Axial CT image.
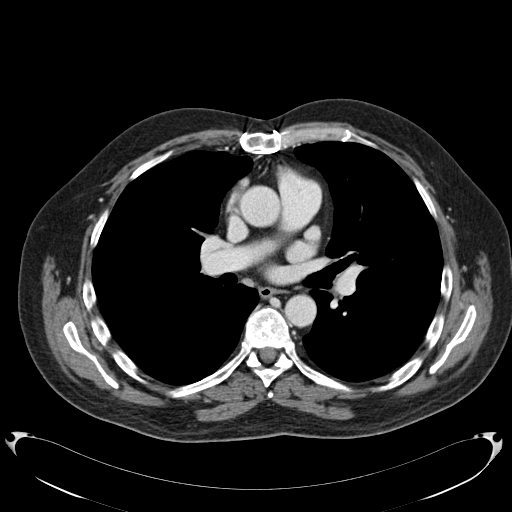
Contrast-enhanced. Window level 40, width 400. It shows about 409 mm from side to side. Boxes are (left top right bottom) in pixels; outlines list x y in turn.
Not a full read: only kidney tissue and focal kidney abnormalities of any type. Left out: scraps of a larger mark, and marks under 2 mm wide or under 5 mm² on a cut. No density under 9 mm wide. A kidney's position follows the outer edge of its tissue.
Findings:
The slice lies above the level of the kidneys, by roughly 12 cm; no kidney tissue is cut.